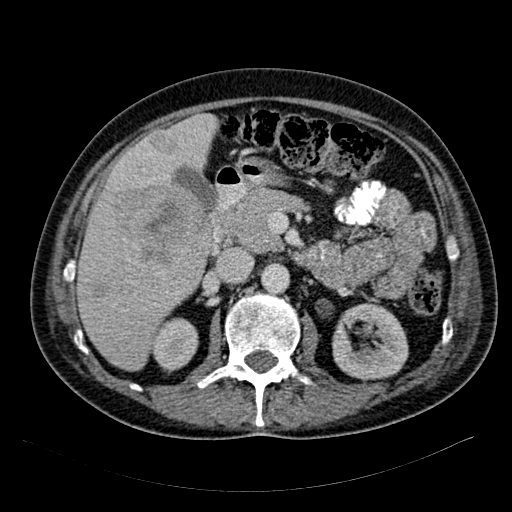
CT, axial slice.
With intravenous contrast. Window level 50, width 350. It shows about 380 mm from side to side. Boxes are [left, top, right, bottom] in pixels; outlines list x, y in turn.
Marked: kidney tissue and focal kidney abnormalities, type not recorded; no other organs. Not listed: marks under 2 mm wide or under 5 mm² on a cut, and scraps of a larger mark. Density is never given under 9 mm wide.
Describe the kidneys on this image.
Right kidney [152, 317, 200, 371], at the level of its upper pole. The left renal parenchyma is at [331, 302, 411, 381].
No focal abnormality is recorded in either kidney on this cut.